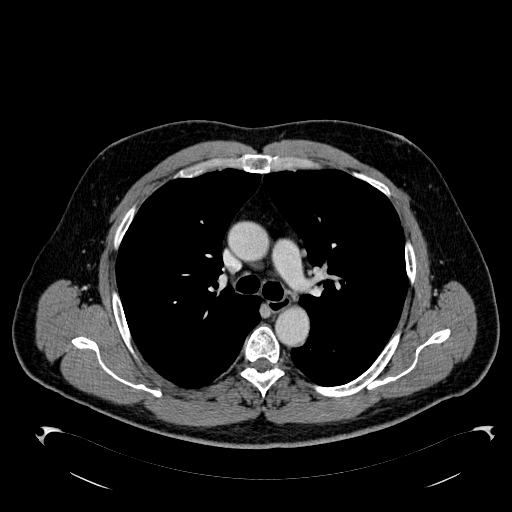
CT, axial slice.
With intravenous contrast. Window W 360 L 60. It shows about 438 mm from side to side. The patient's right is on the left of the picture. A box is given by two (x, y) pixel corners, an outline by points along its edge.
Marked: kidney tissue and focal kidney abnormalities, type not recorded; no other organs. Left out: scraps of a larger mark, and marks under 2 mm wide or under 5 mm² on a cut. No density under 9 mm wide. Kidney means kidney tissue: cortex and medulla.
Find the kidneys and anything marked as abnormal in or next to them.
No kidney is on this slice, which lies about 18 cm above the level of the kidneys.